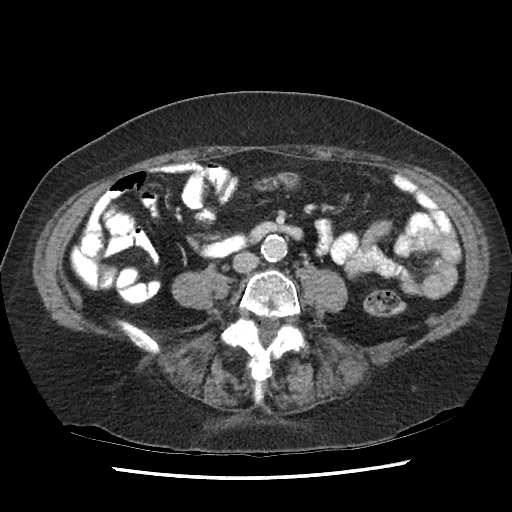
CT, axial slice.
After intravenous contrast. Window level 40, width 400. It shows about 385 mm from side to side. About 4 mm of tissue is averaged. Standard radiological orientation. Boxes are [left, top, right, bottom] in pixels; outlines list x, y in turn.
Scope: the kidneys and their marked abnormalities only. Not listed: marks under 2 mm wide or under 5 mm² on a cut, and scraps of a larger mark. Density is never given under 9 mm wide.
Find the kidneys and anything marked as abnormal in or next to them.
The slice lies below the level of the kidneys, by roughly 3 cm; no kidney tissue is cut.